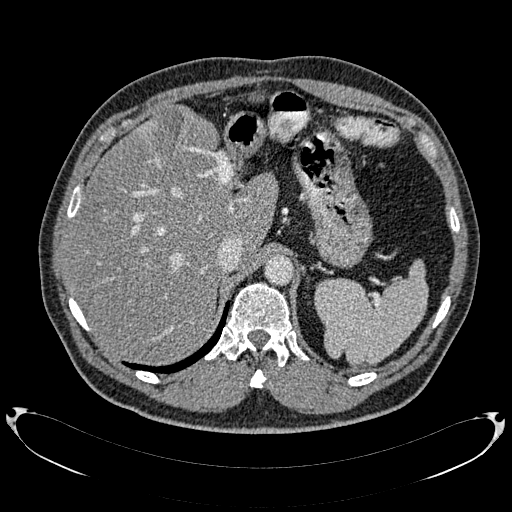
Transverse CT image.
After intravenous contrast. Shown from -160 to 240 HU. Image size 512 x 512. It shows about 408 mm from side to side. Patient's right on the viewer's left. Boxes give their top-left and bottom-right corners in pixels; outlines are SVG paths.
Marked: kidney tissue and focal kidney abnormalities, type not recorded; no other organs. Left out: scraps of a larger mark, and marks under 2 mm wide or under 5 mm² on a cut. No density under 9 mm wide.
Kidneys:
The slice lies above the level of the kidneys, by roughly 4 cm; no kidney tissue is cut.